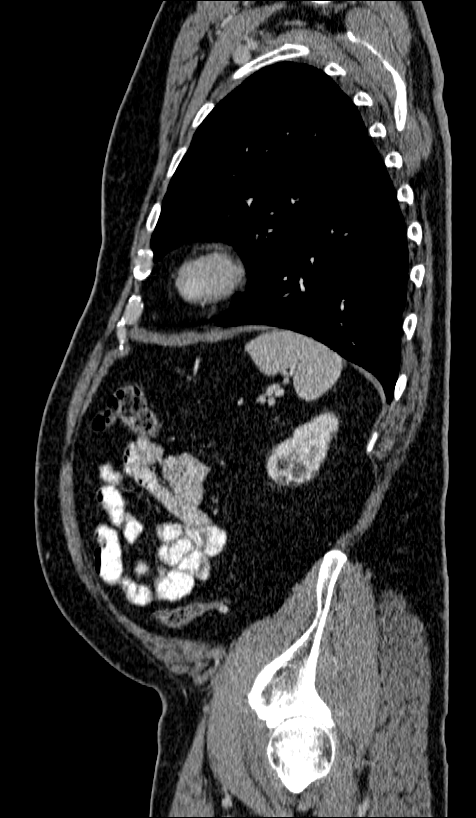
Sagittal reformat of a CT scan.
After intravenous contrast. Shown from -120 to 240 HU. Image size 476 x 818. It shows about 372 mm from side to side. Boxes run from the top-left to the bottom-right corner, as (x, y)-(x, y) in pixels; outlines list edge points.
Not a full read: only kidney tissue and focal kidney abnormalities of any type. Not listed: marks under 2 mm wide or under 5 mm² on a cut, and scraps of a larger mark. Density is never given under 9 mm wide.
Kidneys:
Left kidney tissue: outline (320, 417) (334, 417) (337, 422) (337, 432) (330, 432) (328, 434) (330, 436) (334, 437) (330, 441) (323, 463) (318, 470) (313, 469) (310, 472) (310, 478) (302, 484) (296, 484) (289, 488) (282, 488) (285, 482) (285, 479) (282, 476) (280, 476) (278, 478) (277, 484) (270, 476) (268, 467) (270, 455) (279, 444) (285, 440) (288, 440) (302, 426).
| Finding and side | Description | Size on this cut | Attenuation | Position |
|---|---|---|---|---|
| lesion, left kidney | - | 13 x 9 mm | - | (275, 456)-(289, 473) |
| lesion, left kidney | - | 8 x 7 mm | - | (276, 475)-(287, 487) |
| lesion, left kidney | seen only at its margin on this cut | - | - | (289, 460)-(309, 479) |
| lesion, left kidney | - | 8 x 7 mm | - | (308, 468)-(320, 479) |
| lesion, left kidney | posterior upper pole | 6 x 4 mm | - | (327, 431)-(337, 437) |